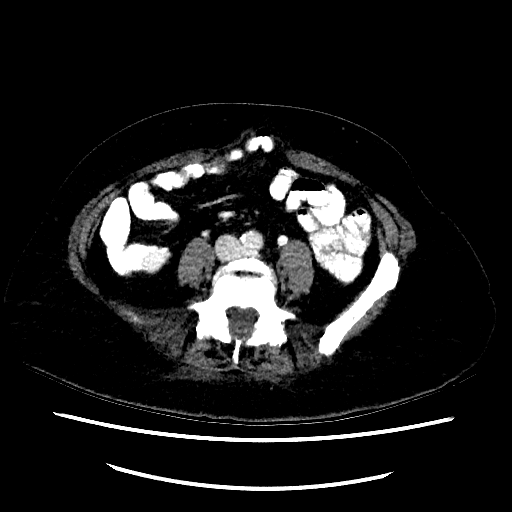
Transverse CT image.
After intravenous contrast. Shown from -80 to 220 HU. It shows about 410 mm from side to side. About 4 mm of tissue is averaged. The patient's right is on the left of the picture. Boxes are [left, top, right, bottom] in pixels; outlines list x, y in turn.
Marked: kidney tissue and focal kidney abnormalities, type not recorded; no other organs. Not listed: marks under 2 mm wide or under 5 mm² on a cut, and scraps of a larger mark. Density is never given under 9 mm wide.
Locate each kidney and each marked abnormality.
Right kidney tissue: [141, 251, 166, 275]; the slice crosses its lower pole. The left kidney ends at about this level.
No abnormality is recorded in the right kidney on this cut.